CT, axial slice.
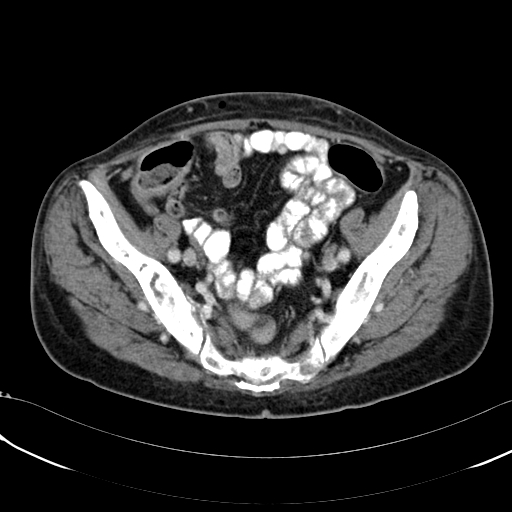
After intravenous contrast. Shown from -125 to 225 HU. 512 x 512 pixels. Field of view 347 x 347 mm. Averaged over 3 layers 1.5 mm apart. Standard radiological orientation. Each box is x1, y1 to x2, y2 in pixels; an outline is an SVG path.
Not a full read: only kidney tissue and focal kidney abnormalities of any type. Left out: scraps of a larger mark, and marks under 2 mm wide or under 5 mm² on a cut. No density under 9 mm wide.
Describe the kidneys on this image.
The slice lies below the level of the kidneys, by about 8 cm; no kidney tissue is cut.